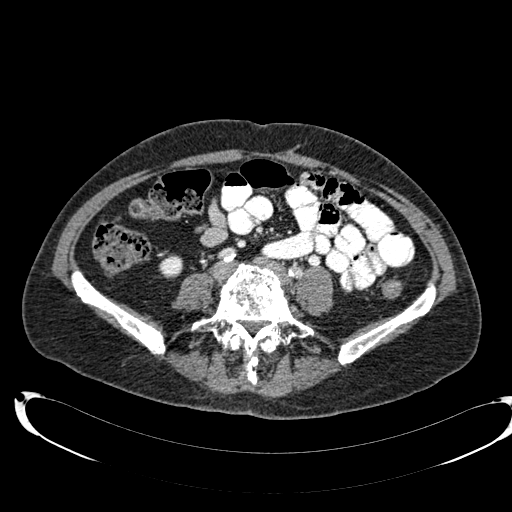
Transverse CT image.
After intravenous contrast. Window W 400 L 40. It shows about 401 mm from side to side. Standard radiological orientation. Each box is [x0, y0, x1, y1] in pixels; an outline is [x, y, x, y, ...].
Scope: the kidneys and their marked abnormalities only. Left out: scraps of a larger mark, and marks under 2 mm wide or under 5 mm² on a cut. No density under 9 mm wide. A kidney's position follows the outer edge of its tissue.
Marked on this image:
The right renal parenchyma is at [160, 255, 184, 277]; the slice crosses its lower pole. The left kidney is not seen on this cut.
The right kidney shows no marked lesion here.